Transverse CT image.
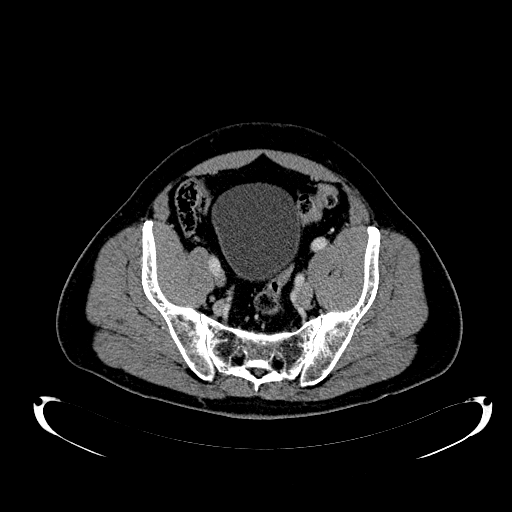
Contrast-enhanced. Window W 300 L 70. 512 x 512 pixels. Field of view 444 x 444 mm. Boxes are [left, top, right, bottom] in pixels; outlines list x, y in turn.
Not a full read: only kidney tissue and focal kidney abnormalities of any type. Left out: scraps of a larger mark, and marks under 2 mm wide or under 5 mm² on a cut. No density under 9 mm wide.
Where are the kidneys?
No kidney is on this slice, which lies roughly 9 cm below the level of the kidneys.
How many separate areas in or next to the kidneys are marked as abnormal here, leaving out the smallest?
None.